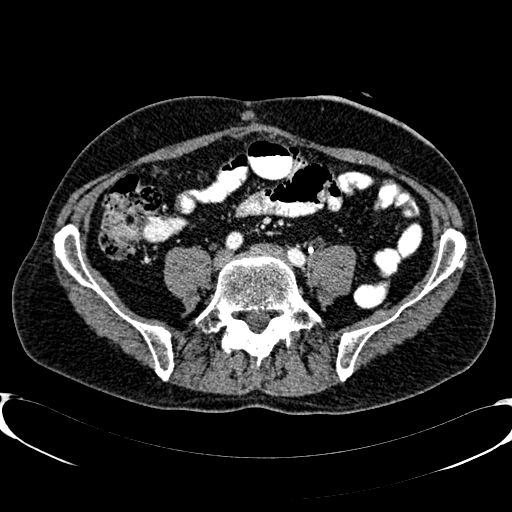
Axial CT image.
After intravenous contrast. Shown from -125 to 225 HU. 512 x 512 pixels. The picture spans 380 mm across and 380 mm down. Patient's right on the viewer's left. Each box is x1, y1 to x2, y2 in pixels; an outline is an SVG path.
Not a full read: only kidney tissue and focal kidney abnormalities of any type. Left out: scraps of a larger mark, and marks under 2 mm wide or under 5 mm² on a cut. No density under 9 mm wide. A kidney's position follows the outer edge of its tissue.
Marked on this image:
No kidney is on this slice, which lies roughly 6 cm below the level of the kidneys.